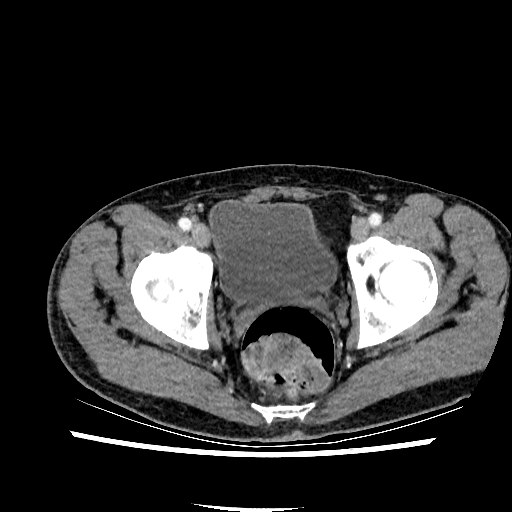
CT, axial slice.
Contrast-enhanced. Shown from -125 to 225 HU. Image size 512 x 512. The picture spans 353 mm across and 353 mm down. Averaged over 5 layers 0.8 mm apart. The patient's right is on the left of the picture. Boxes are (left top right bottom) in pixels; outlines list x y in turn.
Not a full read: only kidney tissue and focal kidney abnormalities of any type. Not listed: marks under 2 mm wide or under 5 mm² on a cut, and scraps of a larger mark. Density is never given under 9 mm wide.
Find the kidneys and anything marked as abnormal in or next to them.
No kidney is on this slice, which lies roughly 17 cm below the level of the kidneys.